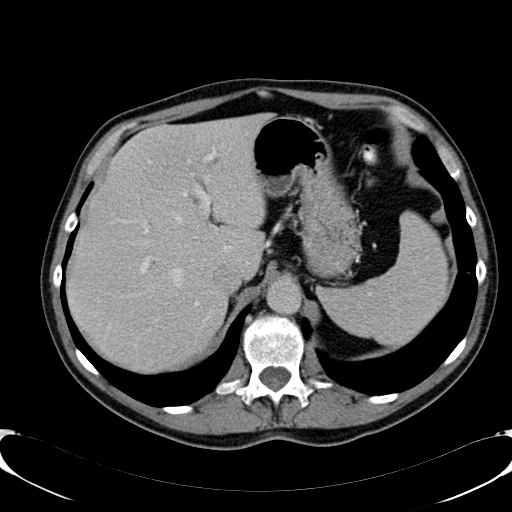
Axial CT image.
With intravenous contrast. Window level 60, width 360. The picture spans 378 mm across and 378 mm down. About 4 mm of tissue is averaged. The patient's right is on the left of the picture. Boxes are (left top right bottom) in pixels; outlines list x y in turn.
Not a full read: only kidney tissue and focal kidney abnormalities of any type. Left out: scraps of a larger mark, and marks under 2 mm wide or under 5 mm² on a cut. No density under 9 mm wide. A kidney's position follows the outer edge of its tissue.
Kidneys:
No kidney is on this slice, which lies less than 3 cm above the level of the kidney.